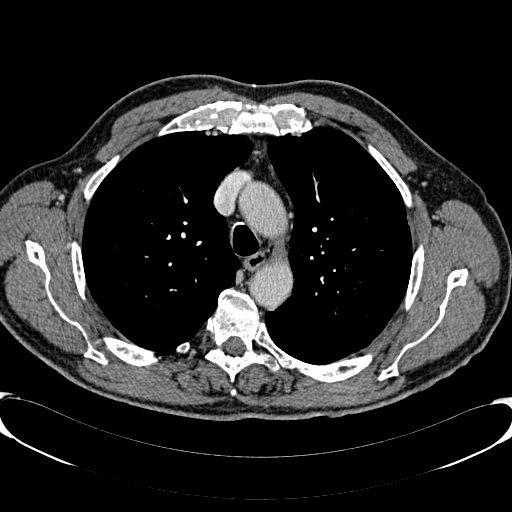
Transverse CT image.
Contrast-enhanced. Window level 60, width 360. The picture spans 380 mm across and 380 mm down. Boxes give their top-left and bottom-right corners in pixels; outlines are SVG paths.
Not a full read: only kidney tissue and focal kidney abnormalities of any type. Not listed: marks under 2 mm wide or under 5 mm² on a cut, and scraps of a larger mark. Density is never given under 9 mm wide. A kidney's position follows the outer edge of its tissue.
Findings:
No kidney is on this slice, which lies about 20 cm above the level of the kidneys.